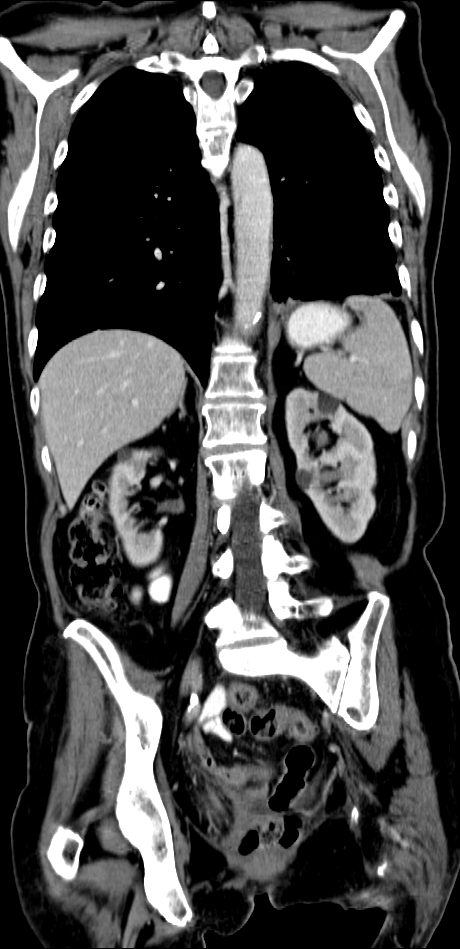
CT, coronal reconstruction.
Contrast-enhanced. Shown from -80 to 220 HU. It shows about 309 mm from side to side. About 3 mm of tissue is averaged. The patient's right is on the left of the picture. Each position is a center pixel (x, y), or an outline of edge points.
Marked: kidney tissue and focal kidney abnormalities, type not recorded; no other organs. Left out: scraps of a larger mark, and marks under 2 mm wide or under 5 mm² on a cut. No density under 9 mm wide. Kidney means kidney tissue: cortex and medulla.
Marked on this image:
Right kidney tissue: outline (133, 449) (141, 449) (145, 451) (154, 452) (152, 457) (145, 463) (145, 475) (130, 490) (126, 499) (131, 515) (135, 521) (136, 527) (141, 533) (153, 534) (156, 532) (161, 532) (162, 544) (157, 557) (152, 562) (145, 564) (137, 564) (131, 561) (127, 554) (123, 541) (115, 525) (109, 493) (111, 475) (116, 463) (118, 461) (125, 462) (130, 460) (132, 457). Left kidney tissue: outline (299, 387) (311, 391) (320, 392) (318, 395) (317, 405) (319, 411) (324, 415) (326, 415) (328, 413) (334, 413) (340, 404) (348, 413) (350, 413) (365, 427) (373, 442) (376, 466) (376, 484) (373, 495) (376, 506) (373, 516) (370, 519) (364, 534) (359, 540) (352, 544) (347, 544) (341, 541) (334, 535) (321, 518) (310, 497) (305, 493) (305, 489) (309, 487) (315, 478) (310, 471) (297, 468) (297, 461) (288, 440) (286, 422) (287, 398) (293, 390).
Abnormality of the right kidney, 11 by 10 mm, at center (125, 454); mean about 15 HU, near water density, hypodense to the adjacent parenchyma (110 HU). Abnormality of the left kidney, medial middle third, 15 by 13 mm, at center (304, 479); average density 10 HU, near water density. Abnormality of the left kidney, upper third, 17 by 16 mm, at center (329, 404); mean about 0 HU, close to water in density, darker than the nearby kidney tissue (about 95 HU).